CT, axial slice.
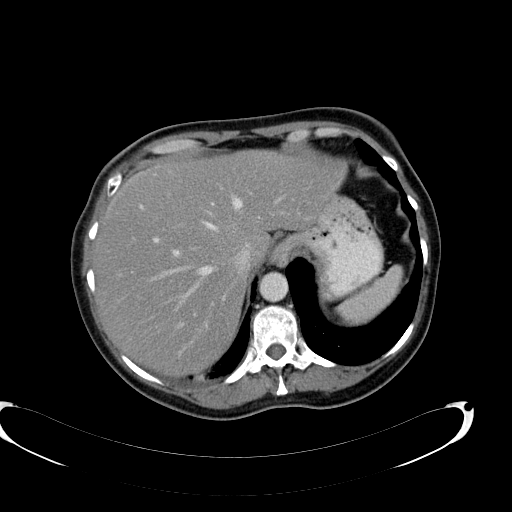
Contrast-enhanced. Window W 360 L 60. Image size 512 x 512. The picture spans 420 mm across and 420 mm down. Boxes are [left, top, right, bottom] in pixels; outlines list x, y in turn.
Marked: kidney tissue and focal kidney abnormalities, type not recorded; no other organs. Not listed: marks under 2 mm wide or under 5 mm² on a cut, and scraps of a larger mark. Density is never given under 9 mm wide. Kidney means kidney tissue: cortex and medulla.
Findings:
This slice is less than 3 cm above the level of the kidneys and shows no kidney.